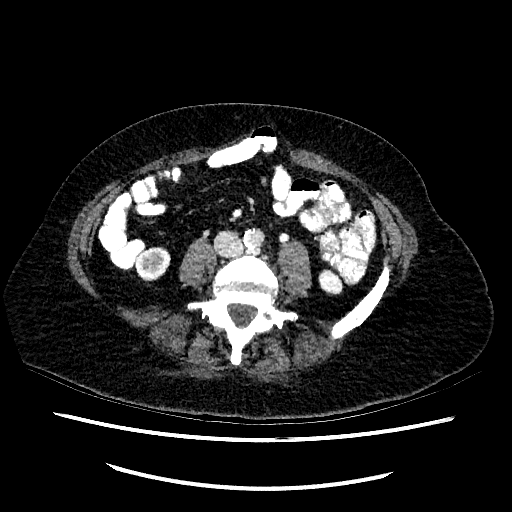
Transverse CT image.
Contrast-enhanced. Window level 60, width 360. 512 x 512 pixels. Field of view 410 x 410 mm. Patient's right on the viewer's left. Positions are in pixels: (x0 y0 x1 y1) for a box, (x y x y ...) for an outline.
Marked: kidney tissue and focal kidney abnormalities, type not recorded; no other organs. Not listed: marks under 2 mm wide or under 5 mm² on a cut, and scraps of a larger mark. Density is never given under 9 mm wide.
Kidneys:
The right renal parenchyma is at (134 247 171 282); the slice crosses its lower third. Left kidney (317 268 344 296); the slice crosses its lower third.
No focal abnormality is recorded in either kidney on this cut.